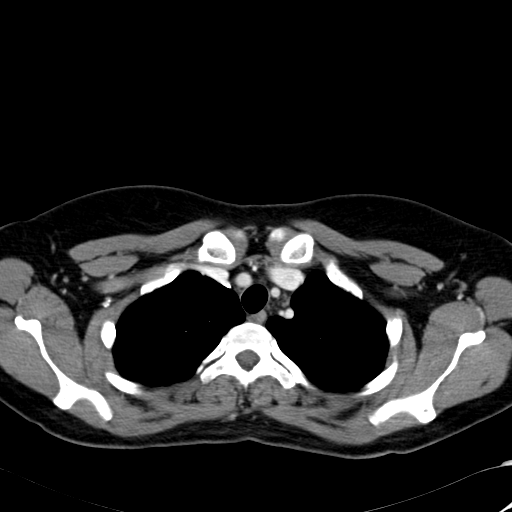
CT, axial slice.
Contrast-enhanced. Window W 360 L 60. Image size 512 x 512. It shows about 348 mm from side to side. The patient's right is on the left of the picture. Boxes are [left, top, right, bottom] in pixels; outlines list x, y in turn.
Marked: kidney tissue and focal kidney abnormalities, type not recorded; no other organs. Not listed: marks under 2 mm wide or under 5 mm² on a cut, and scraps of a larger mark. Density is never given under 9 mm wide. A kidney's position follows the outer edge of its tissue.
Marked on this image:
This slice is roughly 22 cm above the level of the kidneys and shows no kidney.